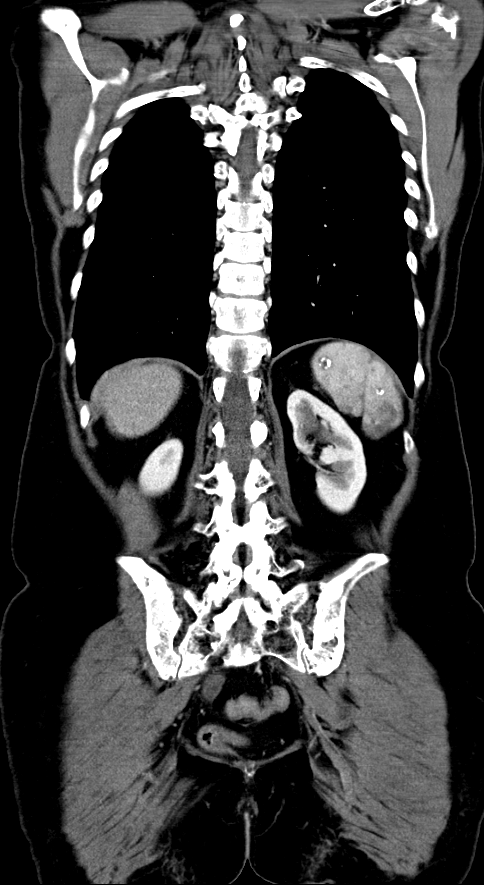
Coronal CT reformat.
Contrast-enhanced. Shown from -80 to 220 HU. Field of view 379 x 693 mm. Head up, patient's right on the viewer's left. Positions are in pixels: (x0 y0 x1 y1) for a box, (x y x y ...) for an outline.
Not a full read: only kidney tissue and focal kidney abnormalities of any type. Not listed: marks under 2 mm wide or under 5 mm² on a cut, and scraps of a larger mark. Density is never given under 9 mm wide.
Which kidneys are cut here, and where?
Right kidney tissue: (138 437 184 495). The left renal parenchyma is at (284 388 369 513).
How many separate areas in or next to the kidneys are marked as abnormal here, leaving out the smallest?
None.
No focal lesion is recorded in either kidney on this cut.